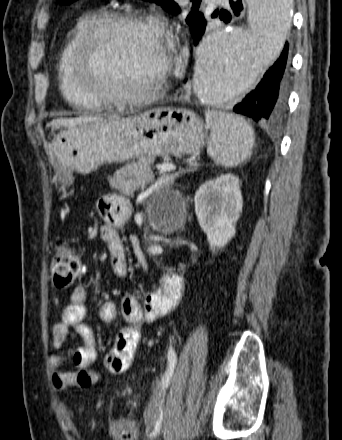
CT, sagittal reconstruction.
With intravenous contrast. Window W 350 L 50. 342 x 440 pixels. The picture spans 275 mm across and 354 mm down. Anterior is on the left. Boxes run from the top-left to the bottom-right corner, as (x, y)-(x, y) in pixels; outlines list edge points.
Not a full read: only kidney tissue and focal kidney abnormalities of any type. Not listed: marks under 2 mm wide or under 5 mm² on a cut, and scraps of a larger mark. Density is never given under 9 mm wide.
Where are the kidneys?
The left renal parenchyma is at (192, 171)-(244, 252).
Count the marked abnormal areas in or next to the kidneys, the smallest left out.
One.
- Left renal focal abnormality, at (206, 184)-(213, 189); smaller than 5 mm in this plane.